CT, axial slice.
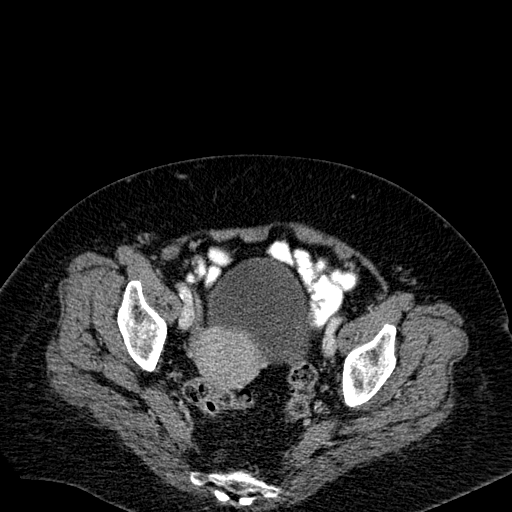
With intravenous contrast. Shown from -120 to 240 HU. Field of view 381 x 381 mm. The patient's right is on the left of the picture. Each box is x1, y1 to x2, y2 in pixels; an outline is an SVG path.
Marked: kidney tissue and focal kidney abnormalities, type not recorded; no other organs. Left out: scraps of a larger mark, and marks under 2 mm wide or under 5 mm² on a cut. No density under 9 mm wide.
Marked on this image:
The slice lies below the level of the kidneys, by about 12 cm; no kidney tissue is cut.